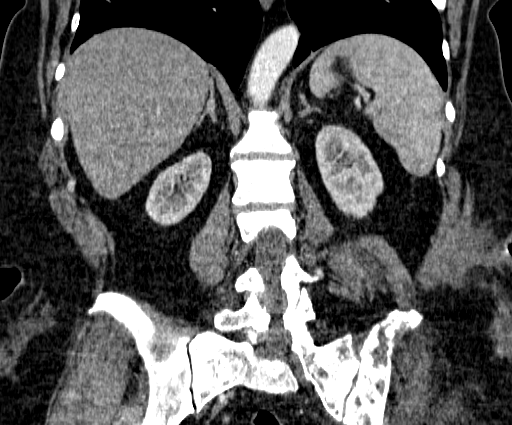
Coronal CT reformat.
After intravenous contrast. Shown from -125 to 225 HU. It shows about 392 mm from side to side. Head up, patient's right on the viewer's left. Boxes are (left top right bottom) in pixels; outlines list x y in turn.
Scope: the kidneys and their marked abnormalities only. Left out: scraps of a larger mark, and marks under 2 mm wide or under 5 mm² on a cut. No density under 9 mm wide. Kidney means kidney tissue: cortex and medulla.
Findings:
Right kidney tissue: (143 149 213 227). Left kidney tissue: (313 123 385 221).
No lesion is recorded in either kidney on this cut.